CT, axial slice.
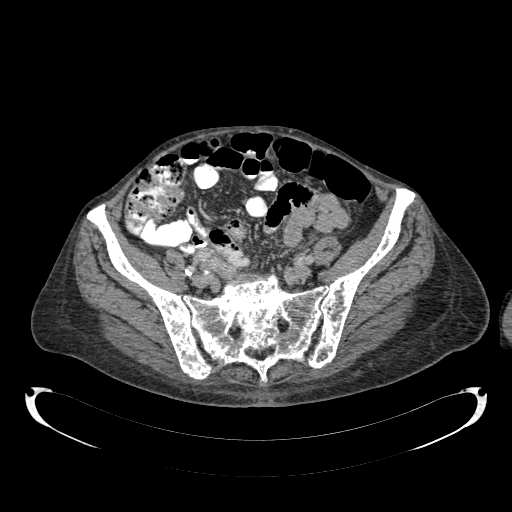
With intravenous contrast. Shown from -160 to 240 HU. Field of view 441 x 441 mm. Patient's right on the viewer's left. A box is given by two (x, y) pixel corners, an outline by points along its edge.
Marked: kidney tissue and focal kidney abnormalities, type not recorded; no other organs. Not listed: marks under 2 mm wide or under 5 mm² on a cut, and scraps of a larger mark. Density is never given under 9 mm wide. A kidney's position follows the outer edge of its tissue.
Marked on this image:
No kidney is on this slice, which lies roughly 3 cm below the level of the kidneys.